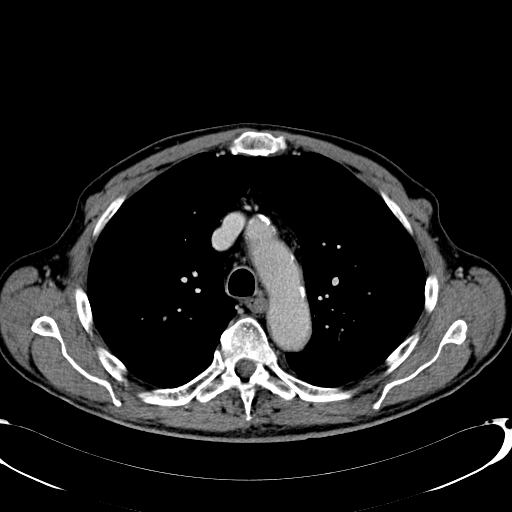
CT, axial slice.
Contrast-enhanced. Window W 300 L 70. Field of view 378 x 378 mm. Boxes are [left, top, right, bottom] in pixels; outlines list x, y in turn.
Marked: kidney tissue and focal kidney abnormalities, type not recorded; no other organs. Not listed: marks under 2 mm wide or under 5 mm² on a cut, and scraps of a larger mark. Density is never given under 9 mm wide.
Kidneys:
This slice is about 22 cm above the level of the kidneys and shows no kidney.